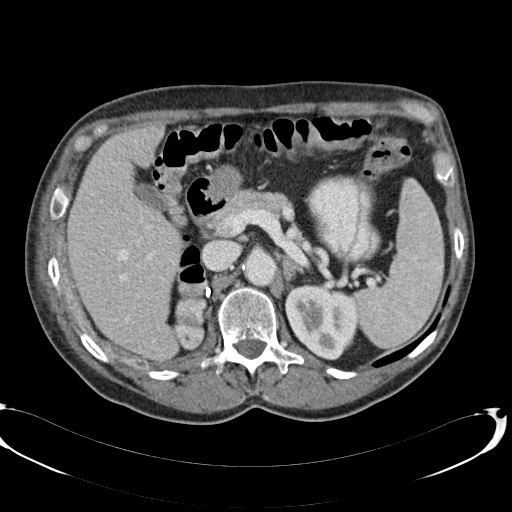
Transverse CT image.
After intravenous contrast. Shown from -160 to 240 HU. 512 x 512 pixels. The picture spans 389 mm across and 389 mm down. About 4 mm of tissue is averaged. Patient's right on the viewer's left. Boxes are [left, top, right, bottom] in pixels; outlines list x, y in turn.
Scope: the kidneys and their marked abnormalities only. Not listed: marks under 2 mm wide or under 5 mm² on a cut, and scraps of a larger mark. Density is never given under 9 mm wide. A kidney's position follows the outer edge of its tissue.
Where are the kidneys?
No right kidney on this image. Left kidney tissue: [284, 284, 359, 362], at the level of its upper pole.
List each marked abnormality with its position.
None to list on this cut.